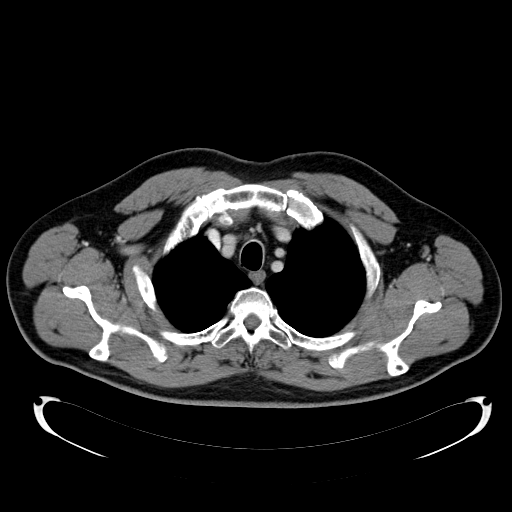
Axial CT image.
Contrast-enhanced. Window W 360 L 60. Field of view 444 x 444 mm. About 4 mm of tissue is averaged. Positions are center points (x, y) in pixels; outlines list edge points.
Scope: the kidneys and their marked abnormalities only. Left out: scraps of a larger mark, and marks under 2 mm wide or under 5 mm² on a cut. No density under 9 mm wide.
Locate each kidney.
The slice lies above the level of the kidneys, by about 26 cm; no kidney tissue is cut.
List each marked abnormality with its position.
None.